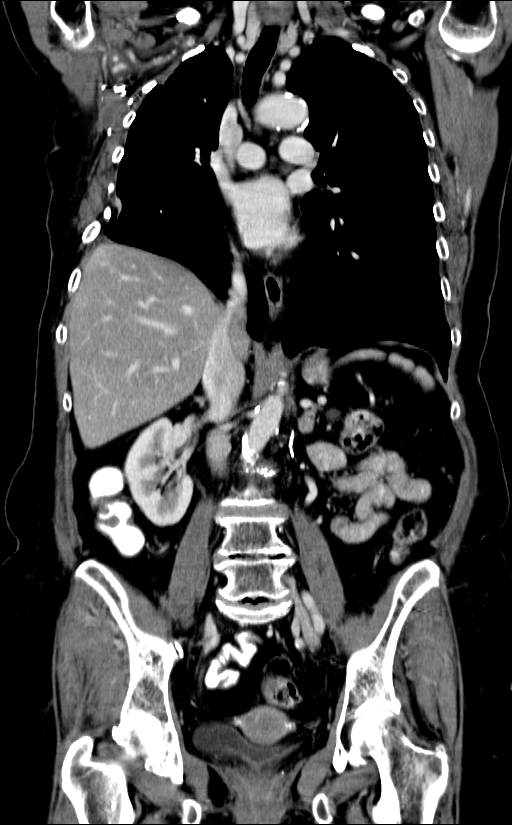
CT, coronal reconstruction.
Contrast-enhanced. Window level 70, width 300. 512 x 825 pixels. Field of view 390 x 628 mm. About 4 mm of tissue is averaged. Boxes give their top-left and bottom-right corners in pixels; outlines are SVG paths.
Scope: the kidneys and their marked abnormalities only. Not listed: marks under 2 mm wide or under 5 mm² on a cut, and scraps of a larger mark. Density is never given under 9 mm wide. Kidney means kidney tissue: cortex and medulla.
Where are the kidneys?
The right renal parenchyma is at x1=123 y1=416 x2=195 y2=529. The left kidney is not seen on this cut.
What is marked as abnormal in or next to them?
No focal lesion is recorded in the right kidney on this cut.